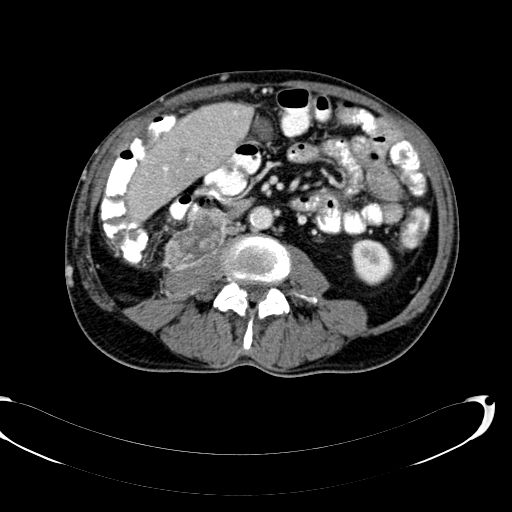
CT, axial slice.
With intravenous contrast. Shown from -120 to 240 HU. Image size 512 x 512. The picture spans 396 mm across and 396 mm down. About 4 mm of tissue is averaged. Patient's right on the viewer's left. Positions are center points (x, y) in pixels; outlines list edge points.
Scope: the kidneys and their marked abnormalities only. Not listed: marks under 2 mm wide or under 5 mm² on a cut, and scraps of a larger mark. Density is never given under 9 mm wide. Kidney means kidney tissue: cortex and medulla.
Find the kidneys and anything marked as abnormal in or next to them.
No right kidney on this image. Left kidney tissue: outline (365, 239) (374, 240) (375, 242) (380, 243) (388, 251) (390, 259) (392, 260) (392, 270) (390, 271) (387, 277) (382, 279) (378, 283) (367, 283) (363, 281) (361, 278) (359, 278) (359, 276) (356, 273) (356, 269) (354, 268) (354, 244) (359, 240), at the level of its lower pole.
The left kidney shows no marked lesion here.